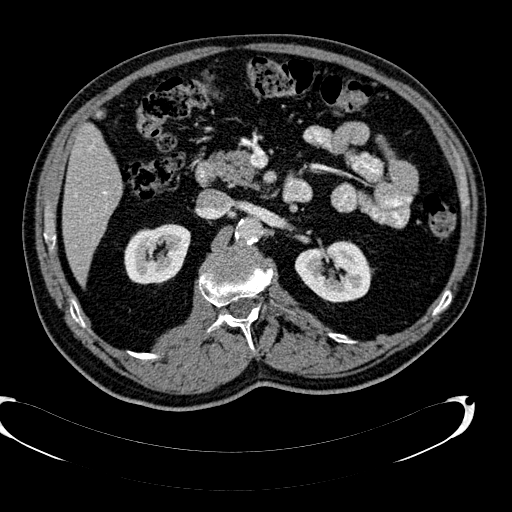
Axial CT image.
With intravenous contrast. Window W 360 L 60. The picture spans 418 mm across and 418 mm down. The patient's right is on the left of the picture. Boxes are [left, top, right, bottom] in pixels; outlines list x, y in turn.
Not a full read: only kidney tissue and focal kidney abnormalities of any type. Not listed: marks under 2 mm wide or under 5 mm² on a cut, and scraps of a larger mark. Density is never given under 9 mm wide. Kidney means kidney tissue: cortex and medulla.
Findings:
The right renal parenchyma is at [123, 222, 192, 286]. Left kidney [293, 239, 373, 304].
No focal abnormality is marked in either kidney on this image.